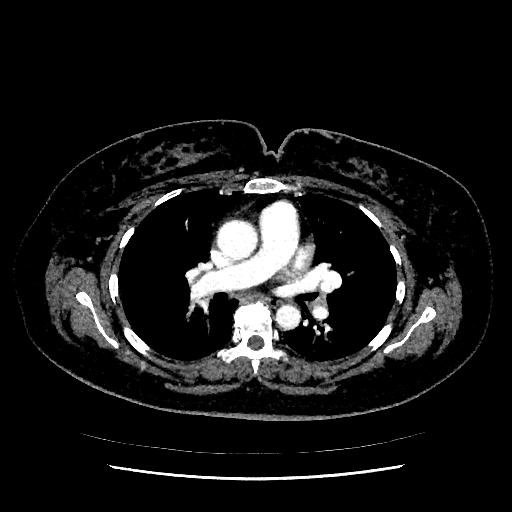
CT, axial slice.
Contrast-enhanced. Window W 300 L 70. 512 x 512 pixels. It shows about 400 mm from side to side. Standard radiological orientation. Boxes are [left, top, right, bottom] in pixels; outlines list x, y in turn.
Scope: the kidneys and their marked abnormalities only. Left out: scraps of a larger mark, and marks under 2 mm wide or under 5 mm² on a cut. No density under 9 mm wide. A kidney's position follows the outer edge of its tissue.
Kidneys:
No kidney is on this slice, which lies roughly 13 cm above the level of the kidneys.